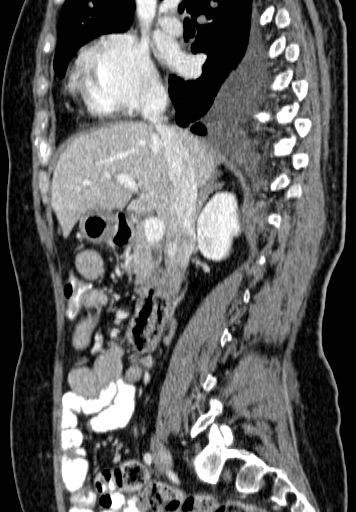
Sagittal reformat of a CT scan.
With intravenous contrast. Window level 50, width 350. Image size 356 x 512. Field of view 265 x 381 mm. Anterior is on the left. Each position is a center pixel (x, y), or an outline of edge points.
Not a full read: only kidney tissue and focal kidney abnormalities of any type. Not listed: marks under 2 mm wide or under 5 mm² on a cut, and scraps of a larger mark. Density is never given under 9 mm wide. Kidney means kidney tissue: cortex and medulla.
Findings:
Right kidney tissue: outline (218, 193) (229, 193) (234, 196) (237, 216) (239, 218) (240, 223) (240, 232) (237, 235) (236, 240) (233, 242) (232, 252) (225, 258) (225, 260) (221, 261) (207, 260) (202, 254) (201, 250) (198, 248) (197, 241) (198, 219) (203, 209) (211, 199).
The right kidney shows no marked focal lesion here.